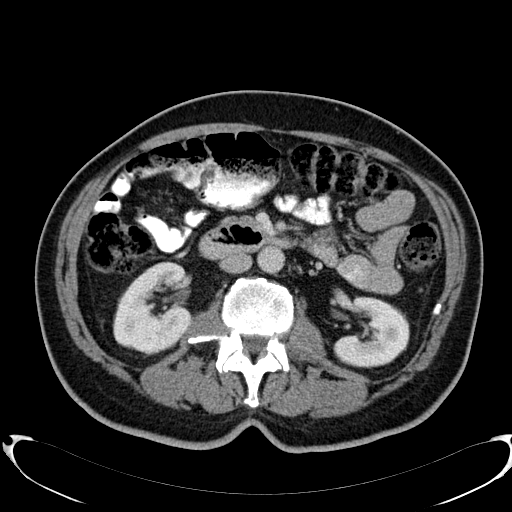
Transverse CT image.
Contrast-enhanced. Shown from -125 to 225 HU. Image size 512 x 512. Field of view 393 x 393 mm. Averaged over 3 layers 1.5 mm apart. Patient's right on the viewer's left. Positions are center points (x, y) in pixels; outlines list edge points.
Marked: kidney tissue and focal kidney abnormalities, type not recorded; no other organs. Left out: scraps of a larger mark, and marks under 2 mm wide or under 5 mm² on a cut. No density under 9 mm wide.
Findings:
Right kidney tissue: outline (164, 262) (175, 263) (182, 267) (182, 269) (185, 272) (185, 281) (182, 281) (178, 288) (176, 289) (165, 288) (163, 284) (161, 285) (159, 288) (155, 289) (151, 293) (149, 298) (146, 299) (146, 304) (150, 306) (151, 316) (159, 319) (161, 318) (162, 315) (166, 313) (169, 309) (171, 309) (173, 306) (177, 305) (182, 307) (183, 309) (188, 311) (190, 315) (189, 327) (186, 329) (184, 335) (172, 347) (166, 348) (164, 350) (159, 350) (158, 352) (146, 353) (142, 352) (141, 350) (128, 347) (127, 345) (120, 344) (116, 340) (116, 337) (114, 337) (114, 324) (117, 307) (119, 306) (121, 297) (128, 290) (130, 285) (143, 272) (153, 267) (155, 264), cut through its mid portion. Left kidney tissue: outline (357, 297) (377, 298) (378, 300) (386, 302) (387, 304) (399, 310) (404, 315) (406, 321) (408, 322) (408, 344) (406, 345) (405, 349) (402, 350) (391, 362) (378, 366) (356, 366) (341, 361) (337, 356) (335, 352) (335, 344) (341, 337) (357, 336) (359, 340) (363, 343) (365, 343) (366, 341) (369, 341) (374, 334) (374, 329) (370, 326) (371, 319) (368, 315) (354, 305) (354, 300), cut through its mid portion.
No abnormality is recorded in either kidney on this cut.